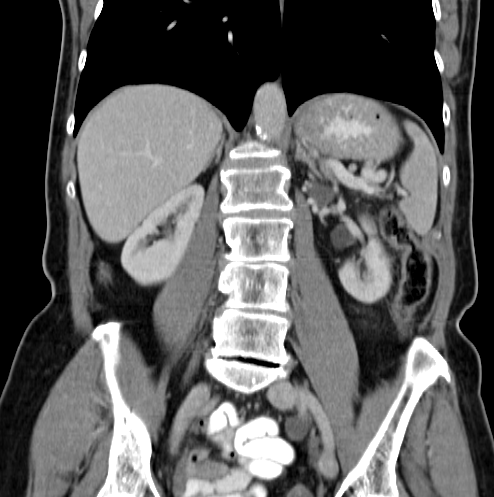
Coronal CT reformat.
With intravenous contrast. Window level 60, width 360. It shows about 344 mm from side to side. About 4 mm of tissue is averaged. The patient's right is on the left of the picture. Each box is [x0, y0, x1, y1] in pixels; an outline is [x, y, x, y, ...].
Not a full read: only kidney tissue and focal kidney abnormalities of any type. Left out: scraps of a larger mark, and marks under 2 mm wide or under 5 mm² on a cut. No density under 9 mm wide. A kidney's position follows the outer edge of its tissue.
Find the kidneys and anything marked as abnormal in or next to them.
Right kidney tissue: outline [192, 185, 200, 185, 204, 189, 204, 201, 182, 260, 179, 262, 174, 272, 162, 282, 153, 285, 140, 284, 128, 273, 121, 262, 121, 254, 129, 235, 141, 225, 145, 218, 154, 209, 156, 209, 166, 200, 168, 200, 178, 192, 188, 189]. Left kidney tissue: outline [361, 220, 367, 220, 370, 222, 374, 233, 374, 237, 381, 244, 389, 259, 390, 270, 392, 275, 392, 281, 386, 294, 376, 302, 371, 304, 361, 303, 358, 300, 354, 299, 344, 288, 339, 277, 339, 271, 347, 260, 356, 259, 363, 269, 364, 267, 364, 262, 361, 259, 360, 252, 369, 244, 370, 236, 365, 230].
The right kidney shows no marked abnormality here.